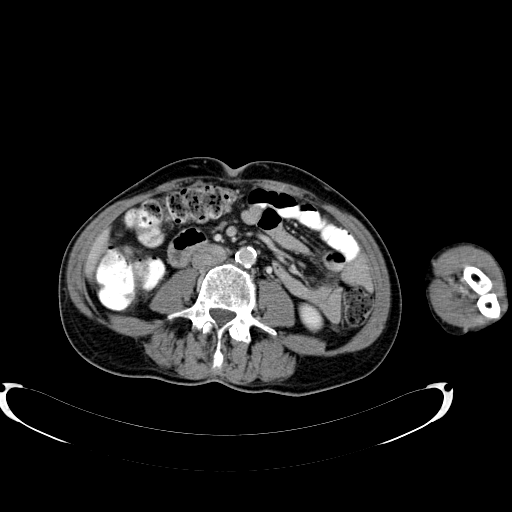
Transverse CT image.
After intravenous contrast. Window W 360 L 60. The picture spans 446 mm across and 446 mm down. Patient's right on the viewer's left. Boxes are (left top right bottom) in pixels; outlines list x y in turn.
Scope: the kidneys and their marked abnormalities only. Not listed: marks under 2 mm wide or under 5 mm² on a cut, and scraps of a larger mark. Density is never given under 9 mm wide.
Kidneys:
The right kidney is not seen on this cut. Left kidney tissue: (297 301 325 333), at the level of its lower pole.
No focal abnormality is marked in the left kidney on this image.